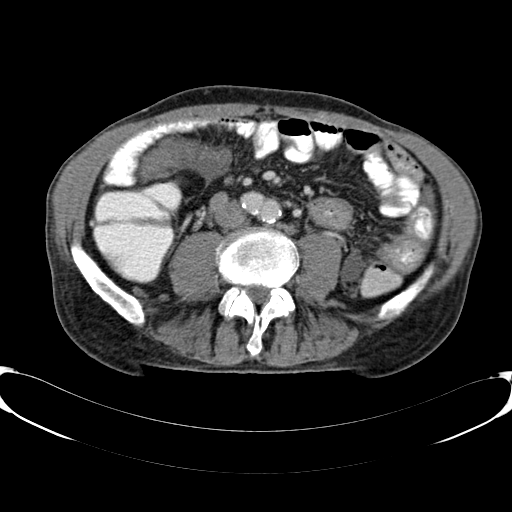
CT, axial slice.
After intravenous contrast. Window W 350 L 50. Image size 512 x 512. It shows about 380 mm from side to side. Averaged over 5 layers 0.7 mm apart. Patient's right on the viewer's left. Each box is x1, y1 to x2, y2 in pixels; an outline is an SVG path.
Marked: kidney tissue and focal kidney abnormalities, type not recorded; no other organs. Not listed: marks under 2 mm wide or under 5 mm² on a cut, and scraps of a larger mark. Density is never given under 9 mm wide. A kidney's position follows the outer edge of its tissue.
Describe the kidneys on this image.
The slice lies below the level of the kidneys, by roughly 4 cm; no kidney tissue is cut.